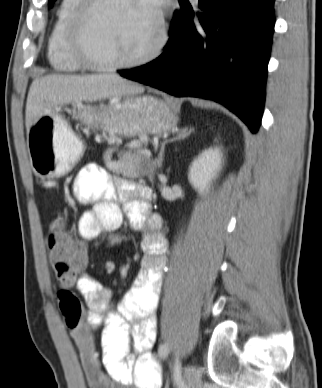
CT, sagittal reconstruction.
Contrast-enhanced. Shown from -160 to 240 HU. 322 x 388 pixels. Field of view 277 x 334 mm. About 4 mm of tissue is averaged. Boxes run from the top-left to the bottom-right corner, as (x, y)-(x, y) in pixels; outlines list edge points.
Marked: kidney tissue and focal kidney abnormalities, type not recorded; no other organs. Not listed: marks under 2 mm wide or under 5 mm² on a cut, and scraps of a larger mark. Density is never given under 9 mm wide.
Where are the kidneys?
The left renal parenchyma is at (187, 145)-(225, 192).
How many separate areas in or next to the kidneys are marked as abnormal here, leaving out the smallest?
None.
No focal abnormality is marked in the left kidney on this image.